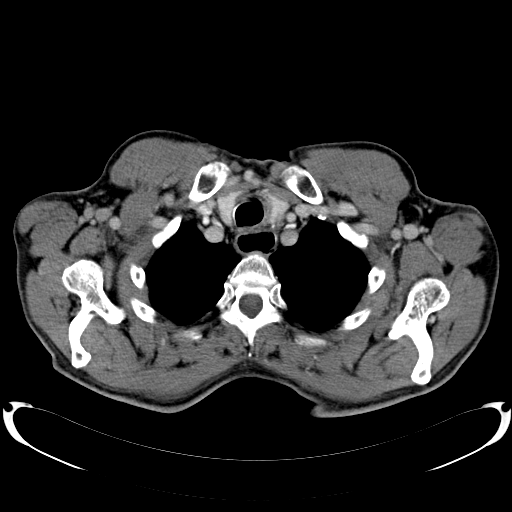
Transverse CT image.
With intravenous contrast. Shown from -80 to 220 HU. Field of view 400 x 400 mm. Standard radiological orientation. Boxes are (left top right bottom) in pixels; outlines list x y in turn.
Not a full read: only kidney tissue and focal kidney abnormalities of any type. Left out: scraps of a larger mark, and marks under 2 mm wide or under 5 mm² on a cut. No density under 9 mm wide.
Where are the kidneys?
This slice is roughly 20 cm above the level of the kidneys and shows no kidney.
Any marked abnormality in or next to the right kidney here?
No.
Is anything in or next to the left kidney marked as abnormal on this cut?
No.